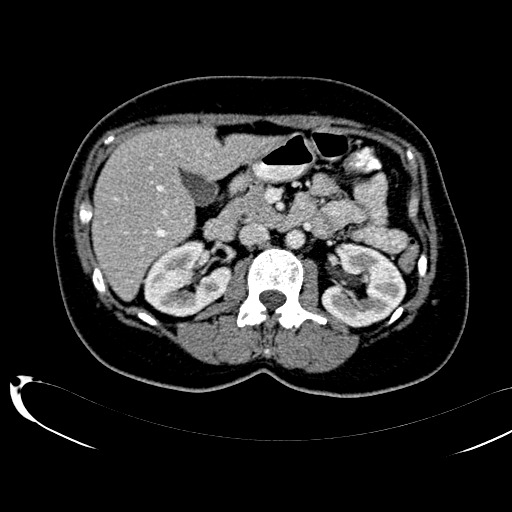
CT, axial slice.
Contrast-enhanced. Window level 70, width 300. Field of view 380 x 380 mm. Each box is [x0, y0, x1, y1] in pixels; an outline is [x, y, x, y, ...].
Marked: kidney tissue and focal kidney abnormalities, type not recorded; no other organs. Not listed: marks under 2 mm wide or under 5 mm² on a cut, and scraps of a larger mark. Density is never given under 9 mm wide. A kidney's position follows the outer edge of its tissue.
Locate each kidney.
Right kidney tissue: outline [192, 242, 202, 243, 203, 252, 199, 259, 193, 263, 192, 276, 190, 281, 180, 290, 183, 292, 189, 292, 192, 295, 193, 295, 195, 290, 201, 284, 201, 281, 204, 277, 207, 277, 212, 272, 223, 268, 229, 269, 230, 273, 227, 288, 219, 297, 202, 308, 197, 313, 193, 313, 188, 316, 178, 316, 164, 313, 154, 308, 145, 299, 145, 289, 150, 271, 155, 263, 165, 254, 175, 248, 179, 249, 184, 244], at the level of its interpolar region. Left kidney tissue: outline [342, 245, 355, 245, 358, 247, 375, 250, 375, 252, 393, 264, 400, 273, 404, 282, 405, 294, 404, 297, 400, 300, 397, 307, 384, 318, 371, 325, 350, 325, 347, 322, 331, 315, 323, 304, 323, 297, 325, 292, 334, 287, 339, 287, 346, 292, 347, 295, 350, 296, 355, 302, 362, 303, 368, 299, 368, 294, 365, 291, 369, 283, 371, 275, 369, 273, 367, 276, 361, 276, 358, 272, 351, 271, 341, 264, 337, 249], cut through its interpolar region.
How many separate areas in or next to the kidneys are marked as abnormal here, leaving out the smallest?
None.
No focal abnormality is marked in either kidney on this image.